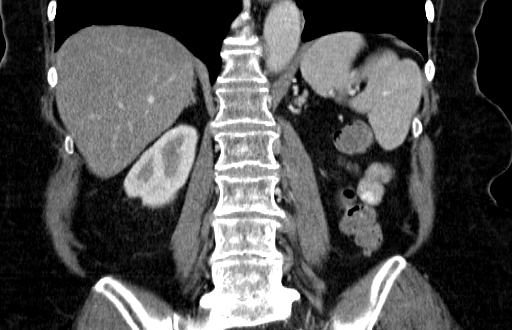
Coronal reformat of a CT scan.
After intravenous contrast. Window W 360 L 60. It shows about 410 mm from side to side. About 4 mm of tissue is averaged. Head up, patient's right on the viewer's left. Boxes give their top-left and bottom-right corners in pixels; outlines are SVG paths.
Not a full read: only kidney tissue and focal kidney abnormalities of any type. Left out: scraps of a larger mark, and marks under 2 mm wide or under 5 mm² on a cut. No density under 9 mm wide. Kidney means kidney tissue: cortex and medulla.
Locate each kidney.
Right kidney x1=123 y1=122 x2=197 y2=207. No left kidney on this image.
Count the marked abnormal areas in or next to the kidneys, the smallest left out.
None.
The right kidney shows no marked focal abnormality here.